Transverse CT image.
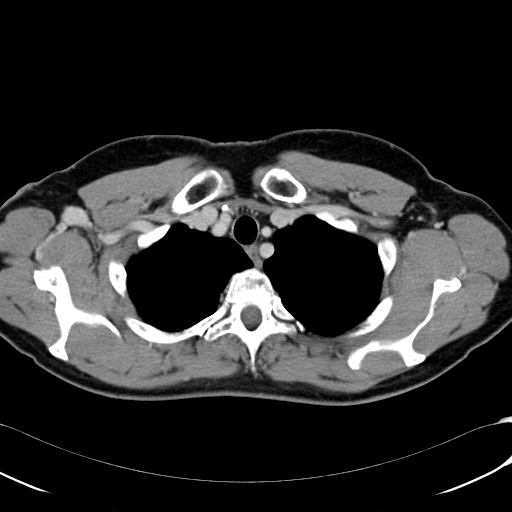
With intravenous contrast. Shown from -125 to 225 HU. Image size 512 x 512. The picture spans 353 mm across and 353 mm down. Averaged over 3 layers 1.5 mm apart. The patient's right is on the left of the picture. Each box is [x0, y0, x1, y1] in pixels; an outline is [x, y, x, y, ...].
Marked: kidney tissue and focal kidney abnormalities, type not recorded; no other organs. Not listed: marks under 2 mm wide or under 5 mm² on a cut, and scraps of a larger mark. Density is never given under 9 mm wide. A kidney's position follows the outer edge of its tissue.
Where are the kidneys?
The slice lies above the level of the kidneys, by roughly 24 cm; no kidney tissue is cut.
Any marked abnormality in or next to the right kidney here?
No.
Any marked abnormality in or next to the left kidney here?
No.